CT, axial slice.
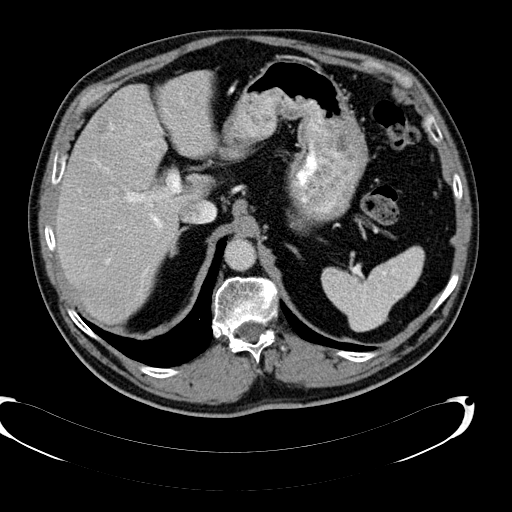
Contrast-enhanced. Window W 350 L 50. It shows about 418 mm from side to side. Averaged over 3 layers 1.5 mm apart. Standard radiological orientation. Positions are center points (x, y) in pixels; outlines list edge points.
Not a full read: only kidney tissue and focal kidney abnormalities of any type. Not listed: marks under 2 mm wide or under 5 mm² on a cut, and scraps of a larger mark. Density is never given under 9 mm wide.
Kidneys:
The slice lies above the level of the kidneys, by less than 3 cm; no kidney tissue is cut.